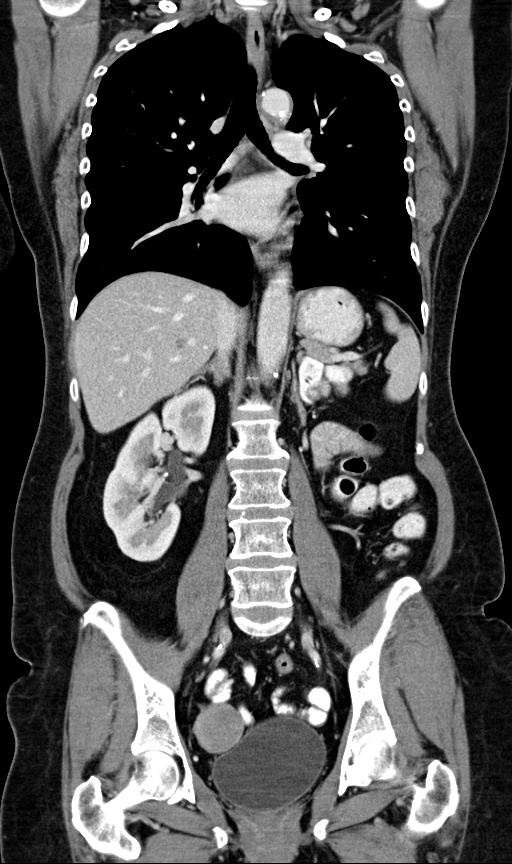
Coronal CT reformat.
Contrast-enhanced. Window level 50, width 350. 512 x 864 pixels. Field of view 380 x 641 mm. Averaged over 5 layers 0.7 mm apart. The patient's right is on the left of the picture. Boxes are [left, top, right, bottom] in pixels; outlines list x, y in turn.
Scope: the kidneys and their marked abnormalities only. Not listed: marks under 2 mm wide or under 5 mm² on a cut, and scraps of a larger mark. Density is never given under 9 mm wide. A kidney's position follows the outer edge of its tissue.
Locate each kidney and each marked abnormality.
Right kidney [101, 383, 218, 564]. The left renal fossa holds no kidney.
No focal lesion is recorded in the right kidney on this cut.